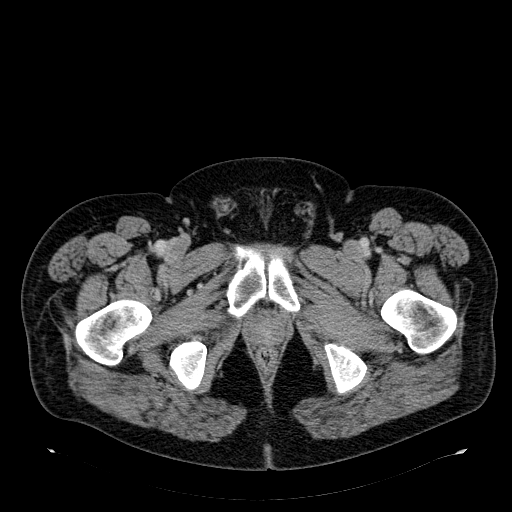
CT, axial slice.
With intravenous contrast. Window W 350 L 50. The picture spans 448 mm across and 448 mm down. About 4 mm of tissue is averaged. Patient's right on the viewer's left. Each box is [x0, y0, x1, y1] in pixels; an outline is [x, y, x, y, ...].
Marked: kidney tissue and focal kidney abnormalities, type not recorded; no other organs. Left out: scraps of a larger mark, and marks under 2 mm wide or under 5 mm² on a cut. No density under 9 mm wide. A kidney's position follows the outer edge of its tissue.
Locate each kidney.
The slice lies below the level of the kidneys, by about 25 cm; no kidney tissue is cut.
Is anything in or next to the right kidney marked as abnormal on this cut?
No.
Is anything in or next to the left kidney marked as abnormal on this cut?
No.